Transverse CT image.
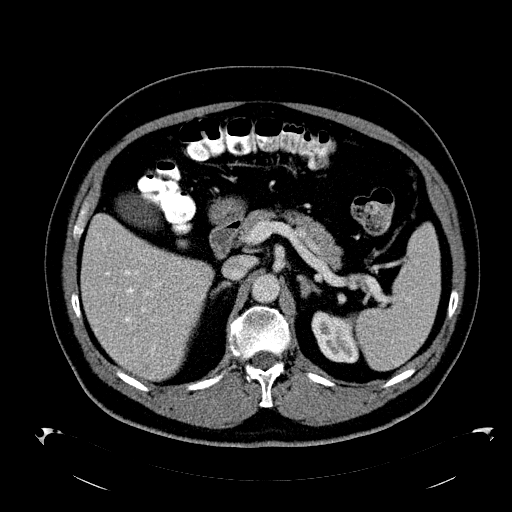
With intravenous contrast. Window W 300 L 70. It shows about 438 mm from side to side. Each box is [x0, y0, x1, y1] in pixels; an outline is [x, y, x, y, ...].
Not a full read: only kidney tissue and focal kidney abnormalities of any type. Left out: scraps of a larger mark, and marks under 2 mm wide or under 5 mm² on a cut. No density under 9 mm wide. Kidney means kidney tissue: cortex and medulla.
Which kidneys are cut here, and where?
This cut lies at the very end of the right kidney. Left kidney tissue: outline [317, 313, 325, 313, 335, 318, 342, 318, 348, 324, 353, 334, 354, 342, 357, 345, 359, 351, 359, 358, 355, 361, 356, 362, 336, 362, 335, 360, 327, 357, 322, 352, 317, 337, 312, 329, 313, 317]; the slice crosses its upper pole.
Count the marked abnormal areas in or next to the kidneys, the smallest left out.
None.
No abnormality is recorded in the left kidney on this cut.